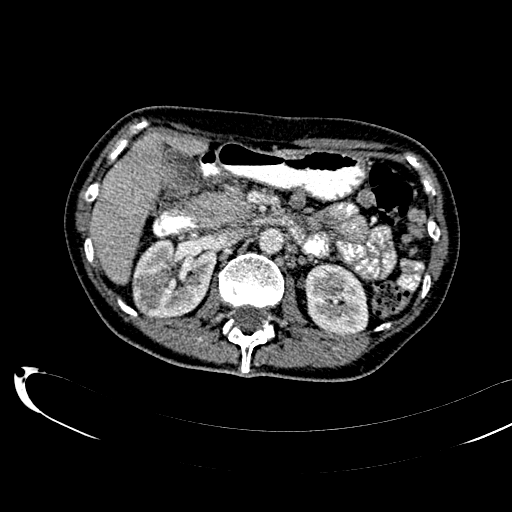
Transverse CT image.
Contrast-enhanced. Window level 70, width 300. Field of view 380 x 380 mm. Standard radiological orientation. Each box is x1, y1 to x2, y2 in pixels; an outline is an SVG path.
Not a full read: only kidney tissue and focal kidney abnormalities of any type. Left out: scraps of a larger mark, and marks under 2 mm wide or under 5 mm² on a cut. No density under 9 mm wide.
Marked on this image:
Right kidney tissue: outline M159 241H170L172 246L174 247V252L172 253V262L174 263L172 266V278L175 279L177 288L182 286L184 281L191 276L193 272V266L195 269L199 257L203 255L201 254L206 253L208 251H214L213 253L216 256V265L214 266L212 278L210 279L209 288L207 289L205 296L203 297L201 302L195 307V309L187 314L180 315L179 317H152L151 315L143 313L135 305V299L133 298V278L135 277L137 263L139 262L141 256L148 250V248L158 243Z. Left kidney tissue: outline M323 264L338 265L339 267L348 269L356 276V278L364 288L366 304L368 305L369 319L368 326L365 328V330L361 331L360 333H331L330 331L323 330L315 325L313 320L311 319L309 315V310L307 309L306 279L307 275L315 267H318L319 265Z, cut through its lower pole.
- Focal lesion of the right kidney, lateral part, 23 x 10 mm, at x1=134 y1=275 x2=168 y2=291; attenuation near 75 HU, lower than the kidney tissue beside it (about 110 HU).
No focal lesion is recorded in the left kidney on this cut.